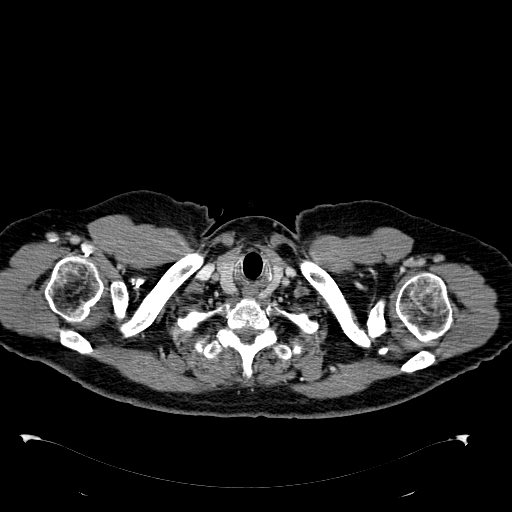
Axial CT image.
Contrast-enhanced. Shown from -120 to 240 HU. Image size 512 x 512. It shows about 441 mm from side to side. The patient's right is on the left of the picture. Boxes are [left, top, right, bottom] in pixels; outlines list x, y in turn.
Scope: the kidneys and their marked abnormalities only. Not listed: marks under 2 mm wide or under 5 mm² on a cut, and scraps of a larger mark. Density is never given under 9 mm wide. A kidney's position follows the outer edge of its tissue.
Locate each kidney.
No kidney is on this slice, which lies about 24 cm above the level of the kidneys.
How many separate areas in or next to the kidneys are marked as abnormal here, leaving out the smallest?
None.